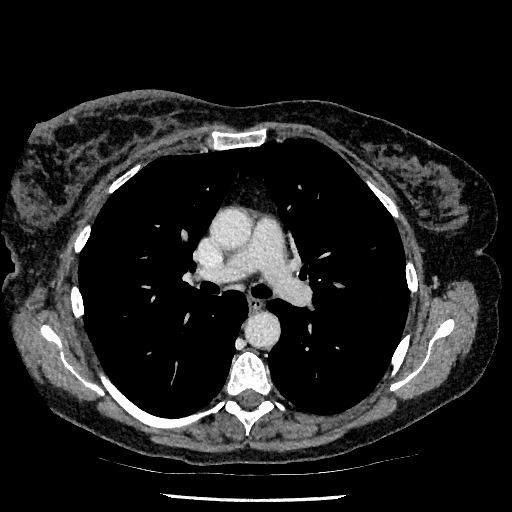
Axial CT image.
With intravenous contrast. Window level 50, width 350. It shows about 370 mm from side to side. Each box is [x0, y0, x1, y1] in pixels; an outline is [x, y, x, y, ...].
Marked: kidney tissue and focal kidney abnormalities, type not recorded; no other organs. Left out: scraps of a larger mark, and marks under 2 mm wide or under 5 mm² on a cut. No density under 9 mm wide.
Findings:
No kidney is on this slice, which lies roughly 16 cm above the level of the kidneys.